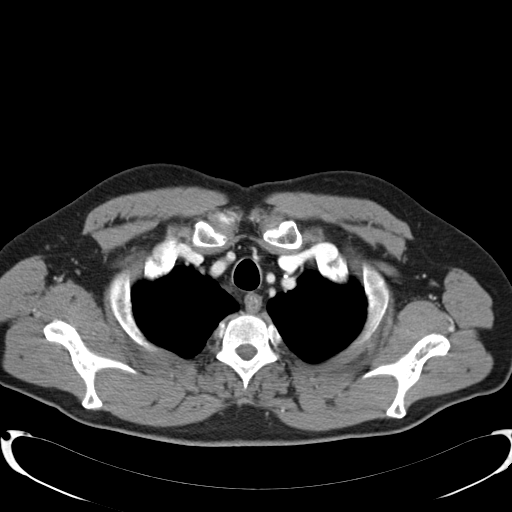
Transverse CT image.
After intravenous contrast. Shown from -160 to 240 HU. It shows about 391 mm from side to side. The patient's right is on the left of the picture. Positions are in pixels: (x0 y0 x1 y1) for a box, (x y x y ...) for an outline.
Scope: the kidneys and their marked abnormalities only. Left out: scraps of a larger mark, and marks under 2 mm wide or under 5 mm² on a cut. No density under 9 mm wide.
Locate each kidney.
No kidney is on this slice, which lies roughly 29 cm above the level of the kidney.
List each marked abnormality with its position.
None.